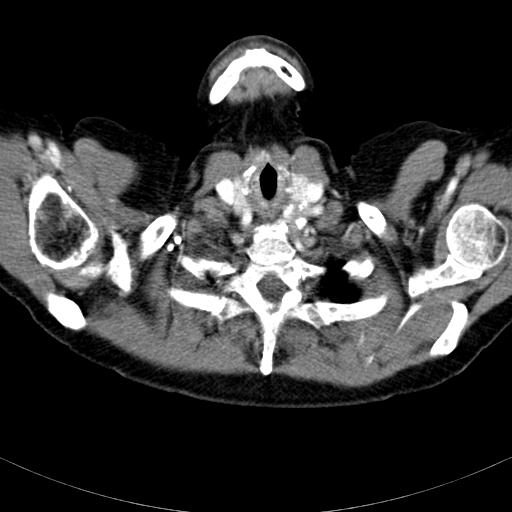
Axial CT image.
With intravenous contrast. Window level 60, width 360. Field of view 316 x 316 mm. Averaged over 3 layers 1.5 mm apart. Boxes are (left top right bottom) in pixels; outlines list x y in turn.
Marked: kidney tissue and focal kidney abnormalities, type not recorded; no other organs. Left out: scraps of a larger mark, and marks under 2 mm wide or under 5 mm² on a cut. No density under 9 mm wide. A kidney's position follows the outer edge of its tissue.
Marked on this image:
This slice is about 19 cm above the level of the kidneys and shows no kidney.